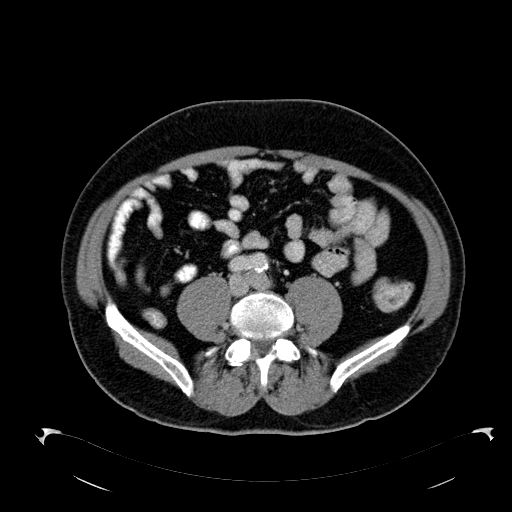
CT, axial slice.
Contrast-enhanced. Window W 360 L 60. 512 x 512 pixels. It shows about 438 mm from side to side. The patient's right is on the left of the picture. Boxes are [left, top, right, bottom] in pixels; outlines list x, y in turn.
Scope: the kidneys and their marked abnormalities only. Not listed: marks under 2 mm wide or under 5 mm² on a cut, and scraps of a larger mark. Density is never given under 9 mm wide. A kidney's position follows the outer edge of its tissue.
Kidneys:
The slice lies below the level of the kidneys, by about 3 cm; no kidney tissue is cut.